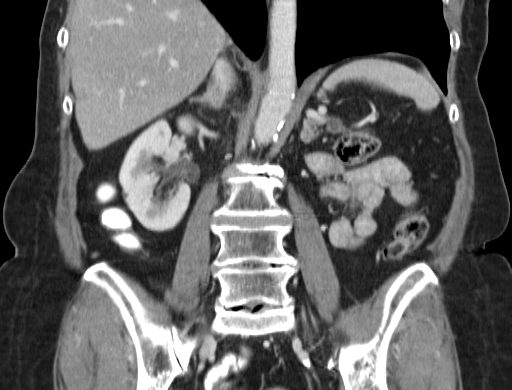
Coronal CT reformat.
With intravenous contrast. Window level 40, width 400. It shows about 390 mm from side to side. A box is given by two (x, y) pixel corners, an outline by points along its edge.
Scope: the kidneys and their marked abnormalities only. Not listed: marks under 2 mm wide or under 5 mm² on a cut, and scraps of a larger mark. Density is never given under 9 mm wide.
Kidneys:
Right kidney tissue: in two parts, outline (160, 120) (165, 120) (168, 122) (169, 127) (171, 129) (171, 142) (170, 149) (163, 156) (154, 159) (154, 170) (156, 178) (154, 188) (152, 190) (154, 197) (157, 200) (165, 200) (172, 189) (179, 183) (187, 183) (189, 185) (190, 198) (185, 213) (179, 223) (174, 228) (166, 232) (153, 232) (140, 223) (127, 205) (126, 199) (128, 195) (123, 192) (121, 183) (119, 181) (119, 173) (127, 151) (134, 141) (144, 130) and outline (184, 117) (188, 117) (194, 123) (193, 131) (190, 134) (183, 132) (179, 125) (180, 120). The left kidney is absent.
- Lesion of the right kidney, at (121, 192)-(129, 200); smaller than 5 mm in this plane.